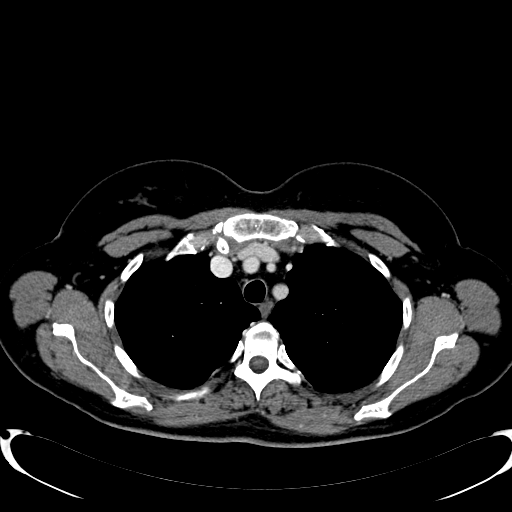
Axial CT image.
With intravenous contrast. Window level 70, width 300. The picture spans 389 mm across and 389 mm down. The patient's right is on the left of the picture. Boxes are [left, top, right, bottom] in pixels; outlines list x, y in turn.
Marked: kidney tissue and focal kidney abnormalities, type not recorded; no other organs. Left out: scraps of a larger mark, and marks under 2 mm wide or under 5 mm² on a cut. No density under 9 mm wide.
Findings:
No kidney is on this slice, which lies roughly 20 cm above the level of the kidneys.